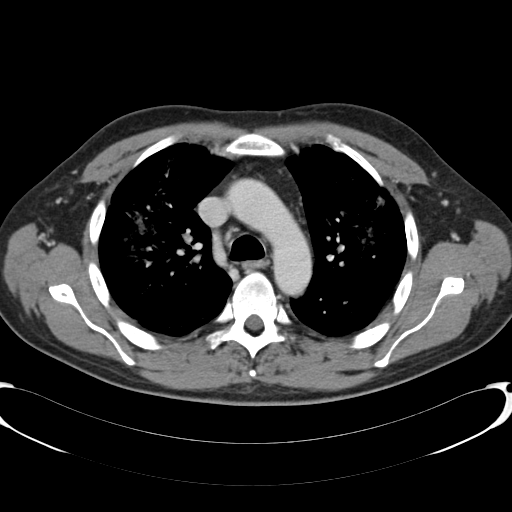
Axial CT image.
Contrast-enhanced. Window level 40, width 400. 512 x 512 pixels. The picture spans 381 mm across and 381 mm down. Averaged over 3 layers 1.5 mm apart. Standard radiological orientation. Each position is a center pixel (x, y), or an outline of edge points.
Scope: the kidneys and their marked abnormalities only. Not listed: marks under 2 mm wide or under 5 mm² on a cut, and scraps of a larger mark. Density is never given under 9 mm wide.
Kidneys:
The slice lies above the level of the kidneys, by about 16 cm; no kidney tissue is cut.